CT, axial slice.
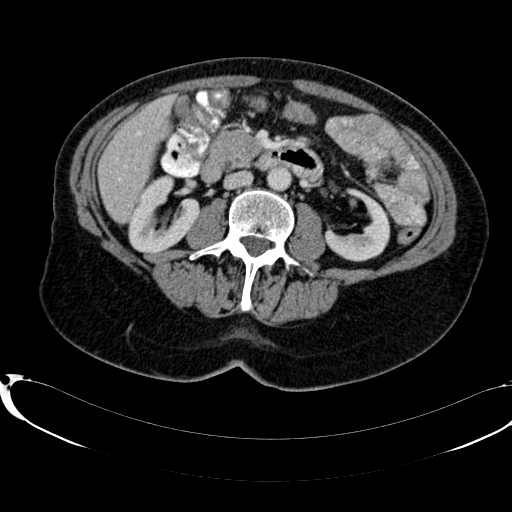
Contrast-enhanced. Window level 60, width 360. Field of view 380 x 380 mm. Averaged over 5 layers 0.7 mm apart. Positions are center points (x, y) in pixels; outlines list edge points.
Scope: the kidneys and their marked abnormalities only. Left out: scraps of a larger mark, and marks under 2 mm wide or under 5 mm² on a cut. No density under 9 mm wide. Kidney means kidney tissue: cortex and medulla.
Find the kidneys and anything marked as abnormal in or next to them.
Right kidney tissue: outline (162, 177) (170, 178) (172, 181) (172, 187) (171, 190) (168, 192) (164, 202) (161, 203) (155, 210) (154, 217) (152, 218) (154, 218) (152, 221) (152, 224) (154, 225) (155, 229) (158, 230) (162, 228) (169, 228) (175, 218) (178, 217) (181, 213) (182, 203) (186, 199) (193, 199) (194, 201) (197, 201) (199, 207) (198, 216) (191, 225) (190, 229) (187, 231) (185, 236) (172, 247) (165, 249) (164, 251) (154, 253) (136, 251) (132, 247) (131, 241) (129, 240) (129, 224) (131, 223) (132, 214) (135, 211) (137, 203) (139, 202) (140, 195) (143, 193) (143, 191) (156, 179). Left kidney tissue: outline (353, 190) (366, 194) (375, 201) (384, 210) (388, 217) (389, 235) (386, 246) (384, 250) (377, 256) (367, 260) (349, 260) (344, 258) (334, 252) (329, 247) (326, 240) (326, 233) (329, 230) (337, 235) (346, 237) (351, 236) (353, 234) (361, 233) (370, 222) (369, 212) (365, 203) (355, 196) (352, 193), at the level of its middle third.
No focal abnormality is marked in either kidney on this image.